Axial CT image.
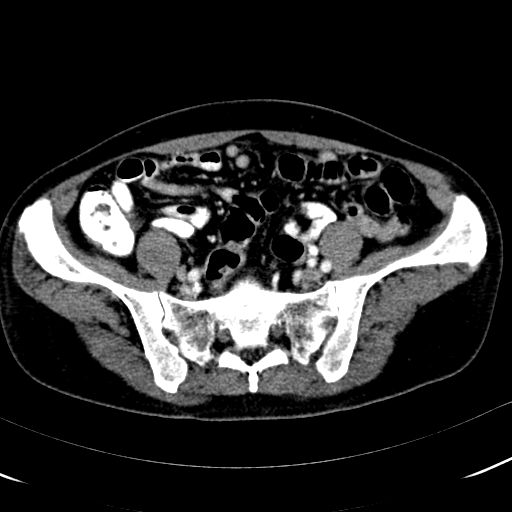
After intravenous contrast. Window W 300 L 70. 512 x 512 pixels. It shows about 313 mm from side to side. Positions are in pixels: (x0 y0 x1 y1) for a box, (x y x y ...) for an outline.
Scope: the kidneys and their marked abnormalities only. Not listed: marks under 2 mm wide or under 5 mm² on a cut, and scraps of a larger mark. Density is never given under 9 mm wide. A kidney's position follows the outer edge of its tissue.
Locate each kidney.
This slice is about 9 cm below the level of the kidneys and shows no kidney.
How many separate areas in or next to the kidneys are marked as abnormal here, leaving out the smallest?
None.